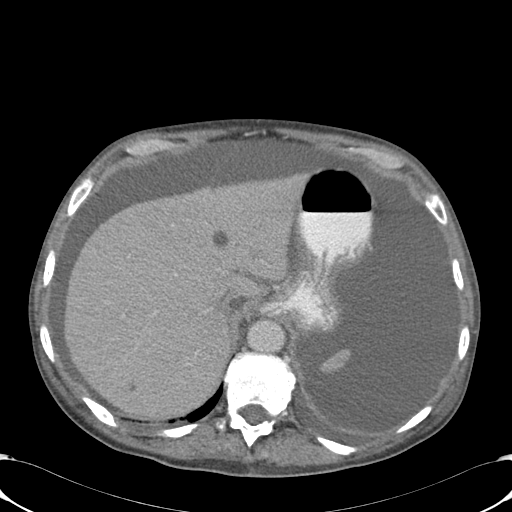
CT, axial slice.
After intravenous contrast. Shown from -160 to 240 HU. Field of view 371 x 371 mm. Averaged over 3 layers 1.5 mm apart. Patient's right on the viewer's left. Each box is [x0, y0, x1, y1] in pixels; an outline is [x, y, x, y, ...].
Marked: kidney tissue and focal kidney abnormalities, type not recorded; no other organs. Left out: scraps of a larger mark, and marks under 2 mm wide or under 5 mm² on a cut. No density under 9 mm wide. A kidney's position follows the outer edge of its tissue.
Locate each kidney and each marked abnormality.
The slice lies above the level of the kidneys, by roughly 6 cm; no kidney tissue is cut.